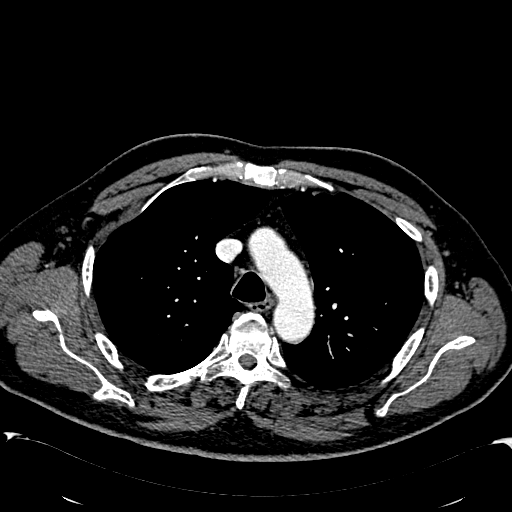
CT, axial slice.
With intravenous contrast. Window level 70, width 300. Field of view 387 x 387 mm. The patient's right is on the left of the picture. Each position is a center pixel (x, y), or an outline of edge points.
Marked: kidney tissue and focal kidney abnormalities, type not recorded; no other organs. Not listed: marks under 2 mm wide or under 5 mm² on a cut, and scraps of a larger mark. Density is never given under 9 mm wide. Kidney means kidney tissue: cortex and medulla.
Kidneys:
This slice is roughly 19 cm above the level of the kidneys and shows no kidney.